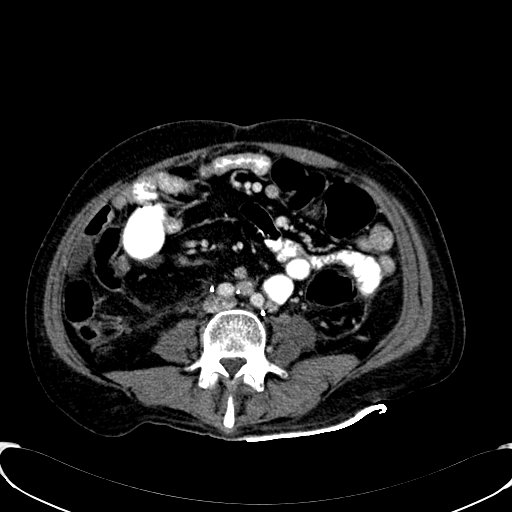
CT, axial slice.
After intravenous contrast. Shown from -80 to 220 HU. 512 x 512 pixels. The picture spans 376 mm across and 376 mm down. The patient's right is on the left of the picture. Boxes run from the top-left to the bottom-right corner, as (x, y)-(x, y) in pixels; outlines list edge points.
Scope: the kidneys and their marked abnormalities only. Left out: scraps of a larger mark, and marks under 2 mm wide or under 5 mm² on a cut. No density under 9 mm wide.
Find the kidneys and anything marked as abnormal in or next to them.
No kidney is on this slice, which lies less than 3 cm below the level of the kidneys.